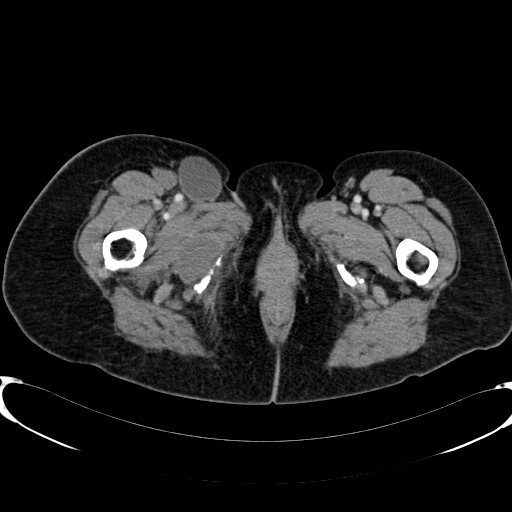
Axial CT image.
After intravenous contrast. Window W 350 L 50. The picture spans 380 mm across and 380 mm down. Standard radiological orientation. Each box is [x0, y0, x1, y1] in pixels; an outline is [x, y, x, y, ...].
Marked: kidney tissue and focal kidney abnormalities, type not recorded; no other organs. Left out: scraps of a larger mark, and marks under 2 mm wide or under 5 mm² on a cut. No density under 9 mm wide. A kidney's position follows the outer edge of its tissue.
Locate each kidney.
This slice is roughly 22 cm below the level of the kidneys and shows no kidney.
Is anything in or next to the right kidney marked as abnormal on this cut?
No.
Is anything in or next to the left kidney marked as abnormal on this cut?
No.